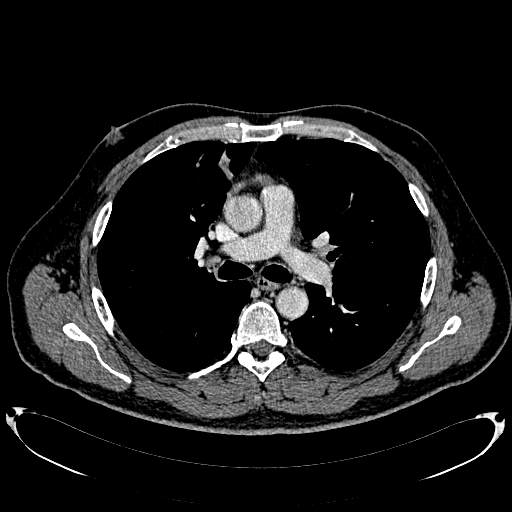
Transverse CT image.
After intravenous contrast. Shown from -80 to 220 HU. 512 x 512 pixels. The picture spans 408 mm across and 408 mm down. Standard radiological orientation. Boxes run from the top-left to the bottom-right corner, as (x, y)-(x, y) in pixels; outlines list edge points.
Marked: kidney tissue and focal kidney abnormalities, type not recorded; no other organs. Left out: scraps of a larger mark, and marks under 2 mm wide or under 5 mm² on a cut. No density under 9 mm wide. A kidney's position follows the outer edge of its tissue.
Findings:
The slice lies above the level of the kidneys, by about 19 cm; no kidney tissue is cut.